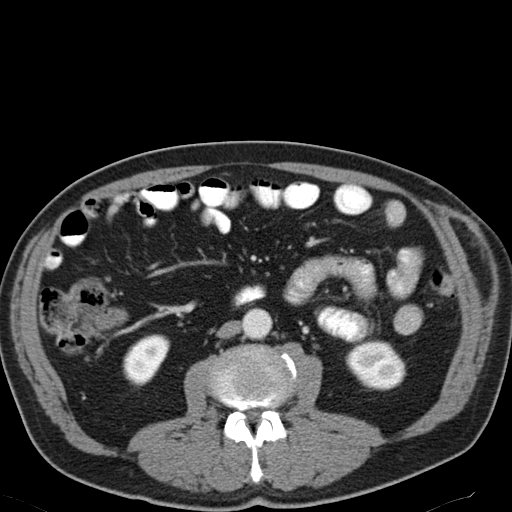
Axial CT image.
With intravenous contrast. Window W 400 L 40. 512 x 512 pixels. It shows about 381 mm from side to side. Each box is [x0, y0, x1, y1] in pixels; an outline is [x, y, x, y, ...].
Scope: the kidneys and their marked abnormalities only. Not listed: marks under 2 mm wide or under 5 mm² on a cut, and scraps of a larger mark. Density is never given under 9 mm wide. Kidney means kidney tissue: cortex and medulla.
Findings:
Right kidney tissue: outline [153, 335, 164, 336, 169, 341, 167, 356, 161, 362, 159, 370, 149, 382, 144, 384, 133, 383, 126, 376, 126, 356, 128, 355, 133, 345, 135, 345, 138, 341, 144, 339, 145, 337], at the level of its lower third. Left kidney tissue: outline [368, 341, 382, 341, 383, 343, 390, 345, 402, 359, 406, 374, 404, 375, 402, 382, 398, 386, 387, 388, 386, 390, 383, 390, 382, 388, 368, 387, 361, 382, 349, 368, 349, 353, 357, 345, 367, 343]; the slice crosses its lower third.
No lesion is recorded in either kidney on this cut.